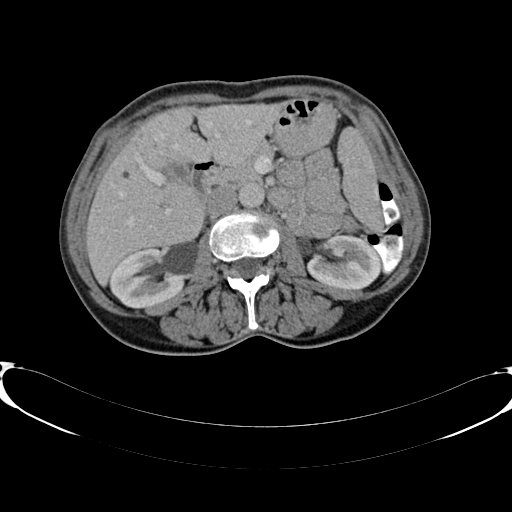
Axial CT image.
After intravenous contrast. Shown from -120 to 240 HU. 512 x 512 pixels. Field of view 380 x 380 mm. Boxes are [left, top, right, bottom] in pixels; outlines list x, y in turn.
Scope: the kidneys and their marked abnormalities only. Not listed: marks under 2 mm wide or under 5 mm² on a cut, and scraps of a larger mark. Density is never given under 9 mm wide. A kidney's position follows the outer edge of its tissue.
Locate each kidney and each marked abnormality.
Right kidney tissue: outline [146, 249, 159, 249, 158, 250, 160, 252, 165, 253, 163, 260, 160, 263, 155, 263, 150, 267, 150, 276, 155, 281, 159, 280, 166, 274, 176, 276, 182, 280, 182, 288, 181, 291, 175, 297, 166, 302, 159, 303, 149, 307, 127, 307, 117, 298, 111, 290, 111, 278, 119, 264, 124, 259], at the level of its mid portion. Left kidney tissue: outline [335, 236, 354, 236, 361, 238, 363, 241, 376, 250, 381, 262, 381, 272, 375, 282, 370, 284, 368, 287, 363, 288, 362, 290, 342, 290, 341, 288, 326, 286, 325, 284, 319, 283, 316, 279, 314, 279, 311, 276, 309, 272, 309, 261, 311, 258, 325, 258, 328, 263, 346, 260, 346, 256, 348, 255, 348, 253, 346, 251, 318, 248, 323, 241].
No focal abnormality is marked in either kidney on this image.